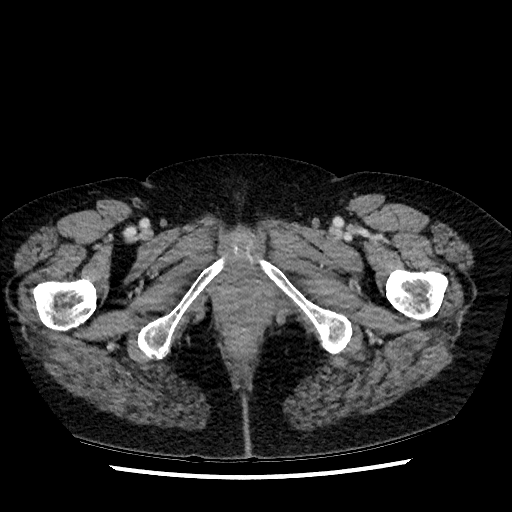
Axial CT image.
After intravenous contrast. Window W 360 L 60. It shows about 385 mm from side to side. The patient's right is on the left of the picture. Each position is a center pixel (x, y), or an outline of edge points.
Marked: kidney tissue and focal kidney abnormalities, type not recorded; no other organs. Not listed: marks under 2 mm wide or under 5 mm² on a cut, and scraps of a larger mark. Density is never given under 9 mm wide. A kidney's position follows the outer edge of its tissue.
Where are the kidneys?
No kidney is on this slice, which lies roughly 23 cm below the level of the kidneys.
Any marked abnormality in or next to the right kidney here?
No.
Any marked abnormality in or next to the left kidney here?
No.